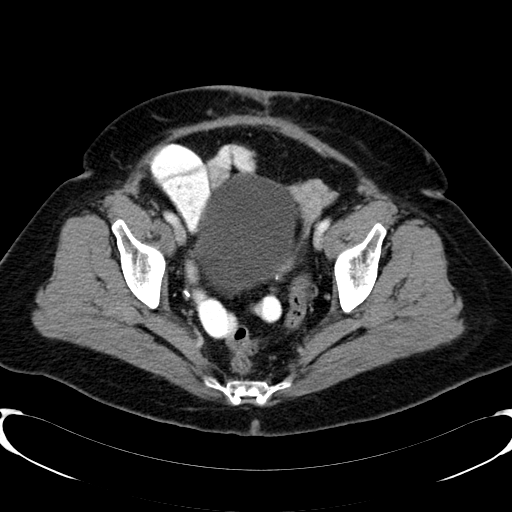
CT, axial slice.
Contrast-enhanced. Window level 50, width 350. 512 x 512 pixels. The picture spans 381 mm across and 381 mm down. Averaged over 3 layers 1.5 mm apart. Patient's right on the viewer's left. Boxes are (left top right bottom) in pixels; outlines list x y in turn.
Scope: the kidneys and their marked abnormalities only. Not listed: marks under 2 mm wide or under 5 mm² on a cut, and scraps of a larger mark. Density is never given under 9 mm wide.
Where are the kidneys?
The slice lies below the level of the kidneys, by about 12 cm; no kidney tissue is cut.
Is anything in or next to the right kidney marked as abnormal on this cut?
No.
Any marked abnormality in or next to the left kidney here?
No.